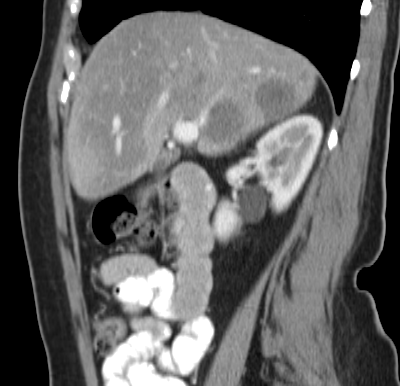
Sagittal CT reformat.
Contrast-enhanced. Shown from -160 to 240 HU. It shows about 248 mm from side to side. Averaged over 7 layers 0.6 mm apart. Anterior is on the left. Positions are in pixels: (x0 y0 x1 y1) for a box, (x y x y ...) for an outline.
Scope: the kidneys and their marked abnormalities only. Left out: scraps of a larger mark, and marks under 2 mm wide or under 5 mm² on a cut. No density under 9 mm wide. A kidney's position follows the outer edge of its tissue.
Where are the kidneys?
Right kidney tissue: in two parts, outline (222 201 228 201 231 204 237 214 237 221 238 222 237 229 226 241 222 241 216 236 215 228 213 223 215 219 215 215) and outline (298 116 313 116 318 119 323 129 322 139 318 154 312 164 311 169 292 202 286 209 276 210 272 205 272 195 270 190 256 170 254 160 255 149 258 141 263 136 266 135 272 128).
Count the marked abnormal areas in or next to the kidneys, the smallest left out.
None.
No focal abnormality is recorded in the right kidney on this cut.